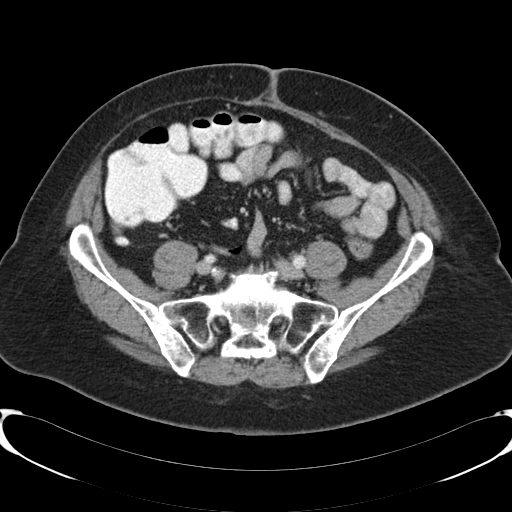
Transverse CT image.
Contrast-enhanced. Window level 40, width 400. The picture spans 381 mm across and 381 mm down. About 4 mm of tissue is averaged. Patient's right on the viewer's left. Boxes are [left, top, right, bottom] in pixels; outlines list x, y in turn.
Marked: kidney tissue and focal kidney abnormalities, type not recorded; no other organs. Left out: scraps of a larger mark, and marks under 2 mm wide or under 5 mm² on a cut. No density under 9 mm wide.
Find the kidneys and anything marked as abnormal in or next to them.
The slice lies below the level of the kidneys, by about 6 cm; no kidney tissue is cut.